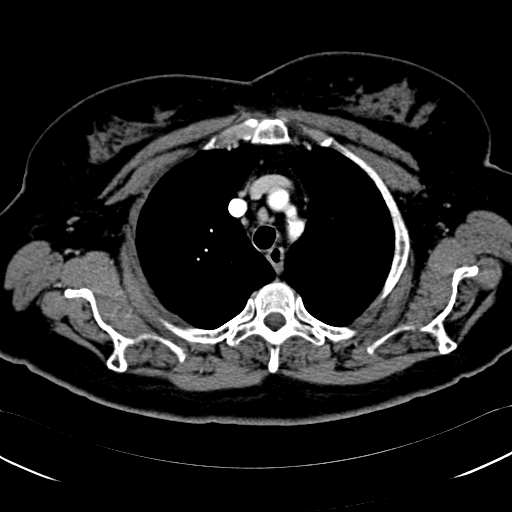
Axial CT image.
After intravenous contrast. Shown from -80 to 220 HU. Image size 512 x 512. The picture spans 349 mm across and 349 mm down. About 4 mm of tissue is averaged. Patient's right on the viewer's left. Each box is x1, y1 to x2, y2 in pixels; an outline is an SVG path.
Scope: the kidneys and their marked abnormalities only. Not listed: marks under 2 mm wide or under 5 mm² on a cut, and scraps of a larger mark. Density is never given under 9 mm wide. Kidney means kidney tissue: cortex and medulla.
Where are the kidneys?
No kidney is on this slice, which lies about 18 cm above the level of the kidneys.
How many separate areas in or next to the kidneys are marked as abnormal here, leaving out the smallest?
None.